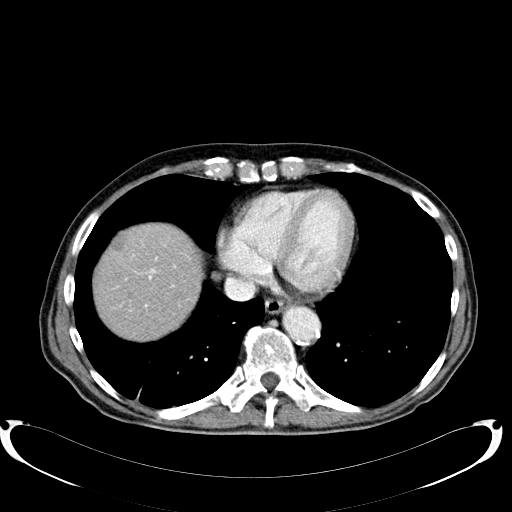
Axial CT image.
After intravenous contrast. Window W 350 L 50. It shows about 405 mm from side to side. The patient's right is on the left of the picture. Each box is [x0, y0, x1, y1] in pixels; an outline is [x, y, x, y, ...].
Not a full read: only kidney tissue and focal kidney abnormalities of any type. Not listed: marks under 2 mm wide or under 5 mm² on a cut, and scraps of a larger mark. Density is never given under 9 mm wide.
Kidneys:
This slice is about 9 cm above the level of the kidney and shows no kidney.